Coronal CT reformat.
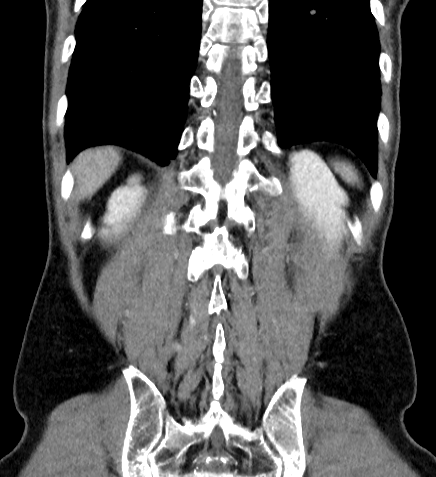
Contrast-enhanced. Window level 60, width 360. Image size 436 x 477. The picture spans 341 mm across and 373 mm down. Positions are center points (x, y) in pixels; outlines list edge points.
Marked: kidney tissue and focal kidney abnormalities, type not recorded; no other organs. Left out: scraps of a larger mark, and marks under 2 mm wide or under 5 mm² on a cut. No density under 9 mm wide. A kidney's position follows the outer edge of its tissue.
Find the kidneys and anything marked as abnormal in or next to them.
Right kidney tissue: outline (133, 177) (140, 179) (140, 184) (144, 189) (143, 201) (135, 208) (132, 216) (124, 223) (120, 230) (114, 236) (100, 236) (99, 232) (102, 227) (102, 221) (104, 219) (106, 206) (109, 200) (115, 191) (122, 186) (126, 185). Left kidney tissue: outline (302, 150) (312, 150) (320, 157) (348, 200) (347, 205) (343, 208) (345, 213) (345, 221) (343, 234) (340, 238) (331, 238) (326, 234) (321, 224) (314, 222) (300, 203) (292, 187) (291, 172) (293, 169) (293, 160) (295, 153) (300, 153).
No focal lesion is recorded in either kidney on this cut.